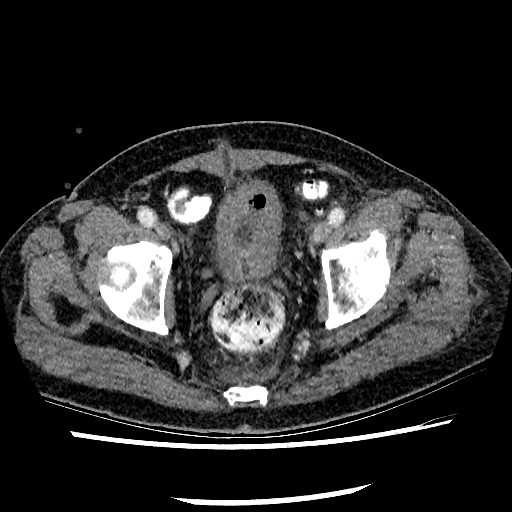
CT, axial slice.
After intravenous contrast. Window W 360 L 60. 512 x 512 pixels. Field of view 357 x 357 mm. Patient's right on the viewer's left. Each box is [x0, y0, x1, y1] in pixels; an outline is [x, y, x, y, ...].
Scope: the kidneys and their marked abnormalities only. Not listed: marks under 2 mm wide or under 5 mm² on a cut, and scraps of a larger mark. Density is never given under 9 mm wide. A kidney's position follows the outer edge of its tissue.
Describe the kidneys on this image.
The slice lies below the level of the kidneys, by roughly 9 cm; no kidney tissue is cut.